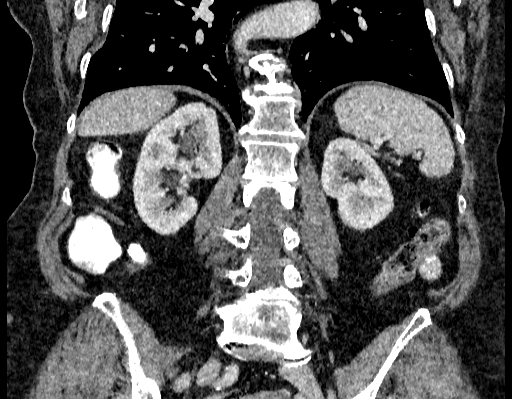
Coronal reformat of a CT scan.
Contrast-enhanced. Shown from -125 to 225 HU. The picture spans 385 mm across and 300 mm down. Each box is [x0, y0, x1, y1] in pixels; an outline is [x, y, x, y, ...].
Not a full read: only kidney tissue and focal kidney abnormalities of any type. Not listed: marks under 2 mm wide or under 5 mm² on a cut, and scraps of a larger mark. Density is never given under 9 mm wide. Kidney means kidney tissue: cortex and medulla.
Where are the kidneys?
Right kidney [131, 99, 224, 237]. Left kidney tissue: [319, 136, 396, 232].
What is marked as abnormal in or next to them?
No focal abnormality is marked in either kidney on this image.